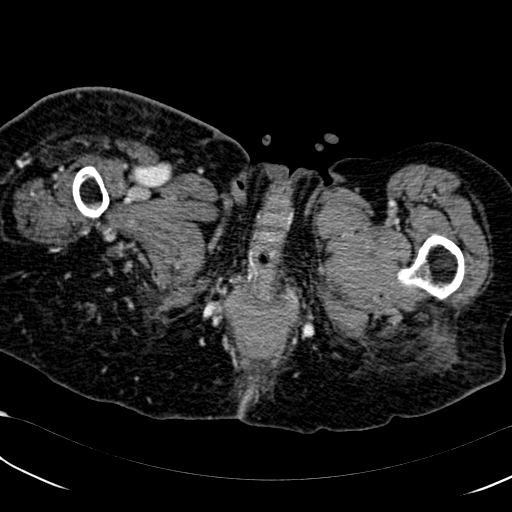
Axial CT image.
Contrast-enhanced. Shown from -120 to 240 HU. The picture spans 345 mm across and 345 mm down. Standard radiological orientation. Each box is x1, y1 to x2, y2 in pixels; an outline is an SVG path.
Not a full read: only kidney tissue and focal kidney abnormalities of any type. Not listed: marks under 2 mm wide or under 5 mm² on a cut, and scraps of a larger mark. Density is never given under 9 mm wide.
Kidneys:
No kidney is on this slice, which lies about 25 cm below the level of the kidney.